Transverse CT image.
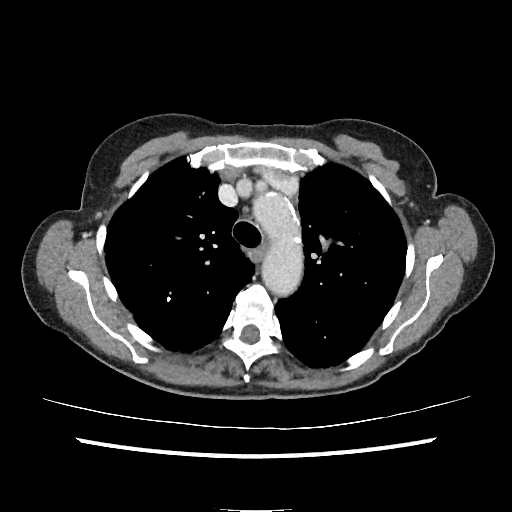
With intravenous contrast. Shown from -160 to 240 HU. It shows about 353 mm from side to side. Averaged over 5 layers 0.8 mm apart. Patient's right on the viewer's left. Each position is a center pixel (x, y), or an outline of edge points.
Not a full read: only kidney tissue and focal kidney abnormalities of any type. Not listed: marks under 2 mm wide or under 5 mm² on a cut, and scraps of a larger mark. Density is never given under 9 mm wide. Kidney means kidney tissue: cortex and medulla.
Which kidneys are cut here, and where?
The slice lies above the level of the kidneys, by about 19 cm; no kidney tissue is cut.
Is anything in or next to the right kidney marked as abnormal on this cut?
No.
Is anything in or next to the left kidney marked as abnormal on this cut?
No.